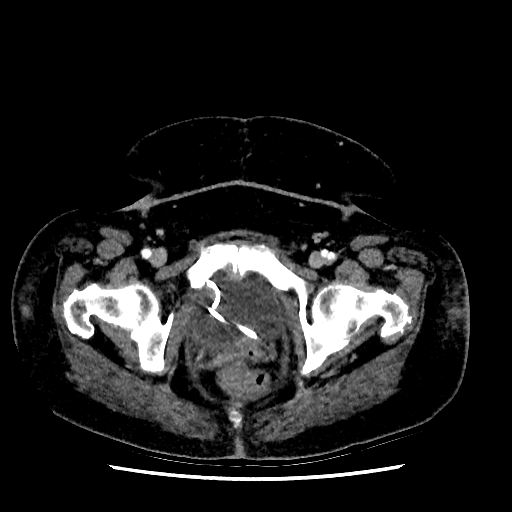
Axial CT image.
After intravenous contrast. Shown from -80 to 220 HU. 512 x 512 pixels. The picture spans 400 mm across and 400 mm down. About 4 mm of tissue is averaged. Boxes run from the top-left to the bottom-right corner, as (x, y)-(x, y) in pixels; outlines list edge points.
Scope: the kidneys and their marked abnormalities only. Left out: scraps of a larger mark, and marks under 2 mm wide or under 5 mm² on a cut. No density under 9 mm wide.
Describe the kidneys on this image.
This slice is roughly 15 cm below the level of the kidneys and shows no kidney.